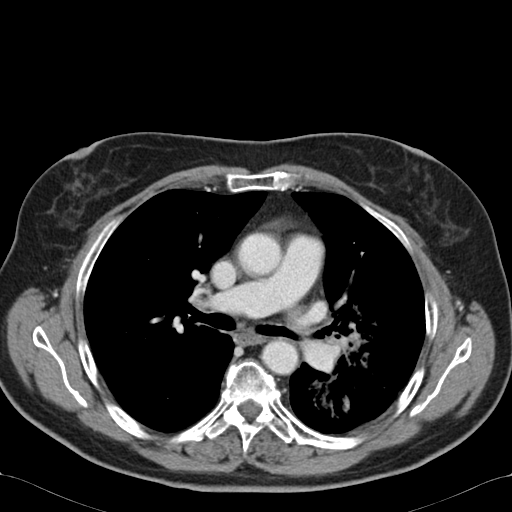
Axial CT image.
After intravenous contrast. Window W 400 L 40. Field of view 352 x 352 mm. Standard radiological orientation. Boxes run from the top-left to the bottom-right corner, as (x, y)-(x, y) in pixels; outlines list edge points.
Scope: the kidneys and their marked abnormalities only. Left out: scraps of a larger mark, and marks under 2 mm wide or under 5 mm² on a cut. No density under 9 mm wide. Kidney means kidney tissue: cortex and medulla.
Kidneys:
No kidney is on this slice, which lies about 15 cm above the level of the kidney.